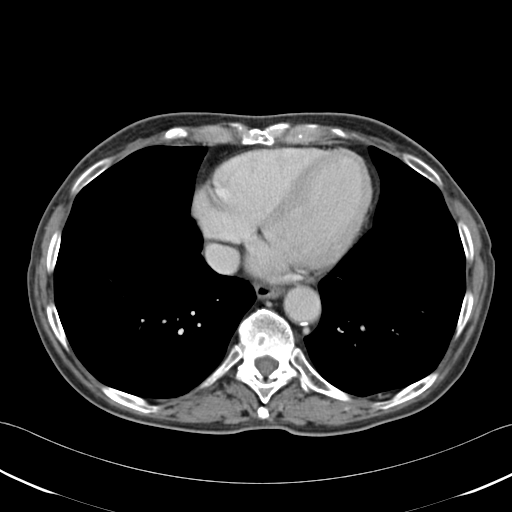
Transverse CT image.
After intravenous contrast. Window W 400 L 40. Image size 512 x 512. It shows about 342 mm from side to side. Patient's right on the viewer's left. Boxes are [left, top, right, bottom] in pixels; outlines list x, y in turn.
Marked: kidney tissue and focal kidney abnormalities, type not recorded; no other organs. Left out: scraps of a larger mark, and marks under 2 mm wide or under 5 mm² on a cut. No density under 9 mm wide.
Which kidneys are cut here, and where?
No kidney is on this slice, which lies about 8 cm above the level of the kidneys.
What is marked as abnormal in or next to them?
None.